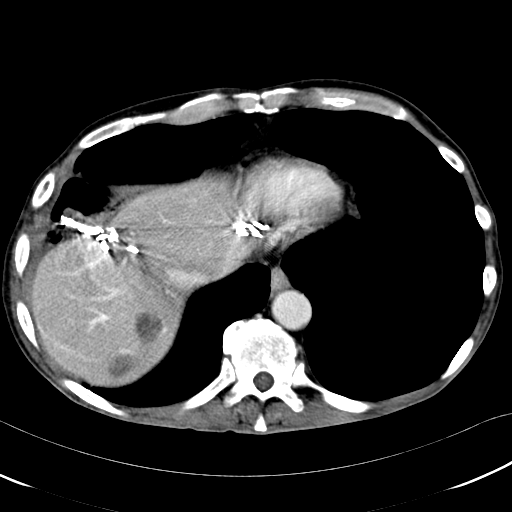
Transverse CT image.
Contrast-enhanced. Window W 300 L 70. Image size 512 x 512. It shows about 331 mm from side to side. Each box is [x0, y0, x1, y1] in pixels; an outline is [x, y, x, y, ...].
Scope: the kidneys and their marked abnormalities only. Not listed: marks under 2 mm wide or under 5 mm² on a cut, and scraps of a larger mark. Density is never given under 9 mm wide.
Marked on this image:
No kidney is on this slice, which lies about 3 cm above the level of the kidneys.